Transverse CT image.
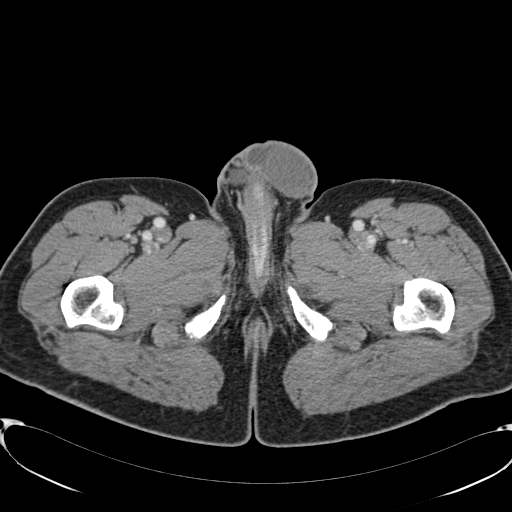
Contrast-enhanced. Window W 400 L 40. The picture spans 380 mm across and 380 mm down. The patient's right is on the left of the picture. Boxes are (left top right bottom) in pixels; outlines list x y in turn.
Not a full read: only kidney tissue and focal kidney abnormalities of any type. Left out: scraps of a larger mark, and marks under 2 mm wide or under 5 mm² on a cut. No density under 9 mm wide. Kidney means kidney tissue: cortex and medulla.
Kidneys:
This slice is about 25 cm below the level of the kidney and shows no kidney.